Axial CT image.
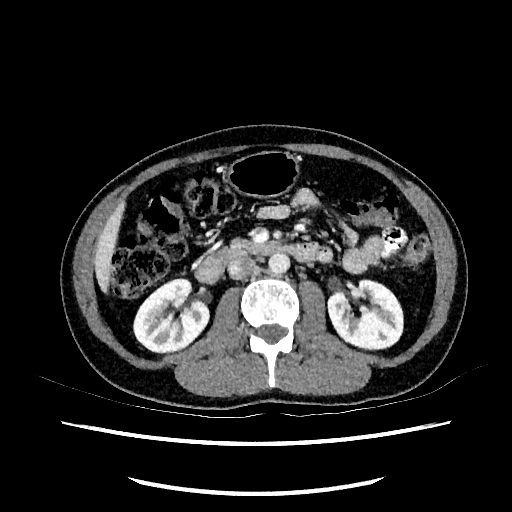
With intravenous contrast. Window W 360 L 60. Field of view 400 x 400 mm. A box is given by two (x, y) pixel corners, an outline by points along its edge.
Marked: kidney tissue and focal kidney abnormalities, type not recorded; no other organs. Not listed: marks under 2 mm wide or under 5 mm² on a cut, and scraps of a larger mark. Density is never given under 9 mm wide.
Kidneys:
Right kidney tissue: (132, 277)-(212, 355), at the level of its mid portion. Left kidney (326, 278)-(406, 352), at the level of its mid portion.
No lesion is recorded in either kidney on this cut.